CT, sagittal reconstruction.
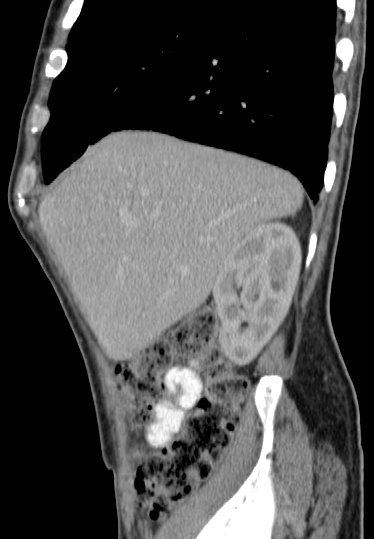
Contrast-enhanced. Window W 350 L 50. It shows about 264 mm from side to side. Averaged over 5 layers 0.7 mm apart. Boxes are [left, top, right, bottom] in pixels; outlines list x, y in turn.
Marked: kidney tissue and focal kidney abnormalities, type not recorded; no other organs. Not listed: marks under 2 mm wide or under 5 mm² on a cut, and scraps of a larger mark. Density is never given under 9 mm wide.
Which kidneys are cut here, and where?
The right renal parenchyma is at [211, 220, 304, 369].
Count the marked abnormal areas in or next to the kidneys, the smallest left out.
Two.
- Right renal focal abnormality, at [252, 294, 260, 300]; under 5 mm on this cut.
- The right kidney has a focal abnormality of 0.9 x 0.7 cm, posterior mid portion, at [270, 279, 283, 292].